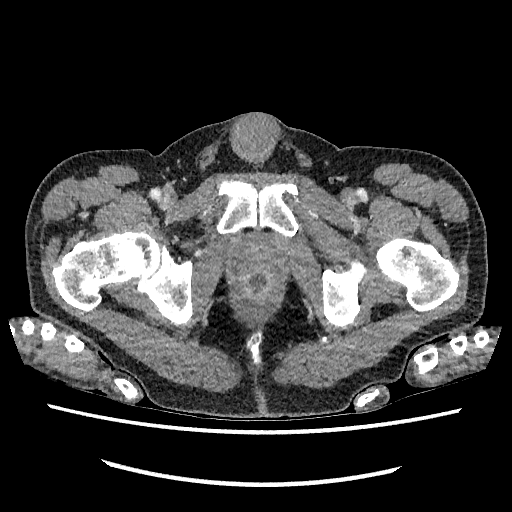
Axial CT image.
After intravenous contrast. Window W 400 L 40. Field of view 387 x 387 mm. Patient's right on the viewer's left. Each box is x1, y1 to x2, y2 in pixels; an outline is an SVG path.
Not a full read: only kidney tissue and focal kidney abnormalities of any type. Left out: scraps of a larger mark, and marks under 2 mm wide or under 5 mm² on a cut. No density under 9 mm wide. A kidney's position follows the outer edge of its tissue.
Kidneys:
The slice lies below the level of the kidney, by about 21 cm; no kidney tissue is cut.